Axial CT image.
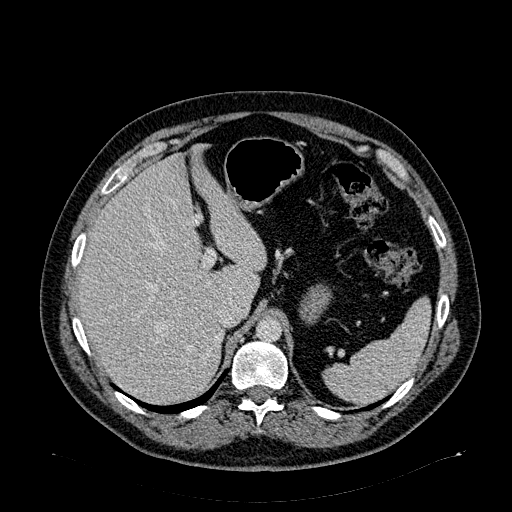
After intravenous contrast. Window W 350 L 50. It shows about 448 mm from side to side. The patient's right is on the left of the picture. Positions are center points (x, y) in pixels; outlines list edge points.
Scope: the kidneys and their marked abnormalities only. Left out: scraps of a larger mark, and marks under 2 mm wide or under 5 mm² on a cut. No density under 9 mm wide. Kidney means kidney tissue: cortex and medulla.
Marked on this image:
No kidney is on this slice, which lies less than 3 cm above the level of the kidneys.